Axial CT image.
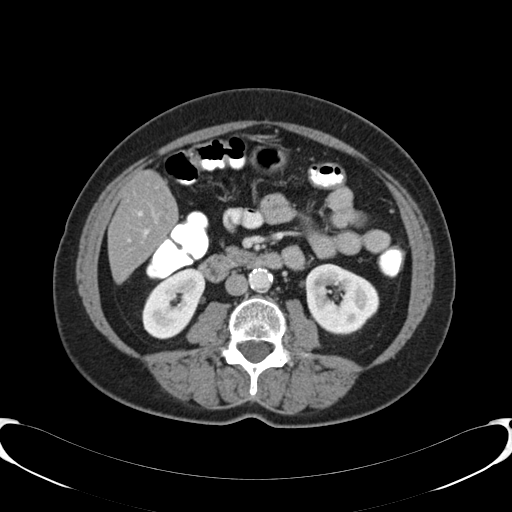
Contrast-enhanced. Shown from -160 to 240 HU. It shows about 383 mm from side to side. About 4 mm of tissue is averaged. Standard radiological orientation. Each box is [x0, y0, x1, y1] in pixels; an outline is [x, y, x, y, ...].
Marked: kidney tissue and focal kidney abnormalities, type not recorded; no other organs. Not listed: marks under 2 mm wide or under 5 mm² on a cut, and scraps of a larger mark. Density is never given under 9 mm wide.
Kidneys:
Right kidney tissue: outline [189, 268, 194, 268, 200, 271, 205, 277, 205, 289, 199, 300, 197, 310, 194, 316, 189, 324, 178, 335, 174, 337, 159, 339, 152, 336, 144, 328, 142, 318, 145, 302, 150, 292, 167, 278, 179, 271]. Left kidney tissue: outline [324, 264, 336, 265, 342, 269, 362, 277, 369, 281, 378, 293, 379, 306, 375, 314, 358, 330, 347, 334, 331, 333, 325, 330, 311, 314, 307, 303, 306, 279, 308, 278, 309, 274, 313, 269].
Left renal focal abnormality, at [313, 279, 325, 288]; seen only at its margin on this cut.
The right kidney shows no marked focal abnormality here.